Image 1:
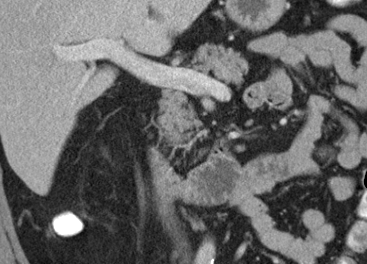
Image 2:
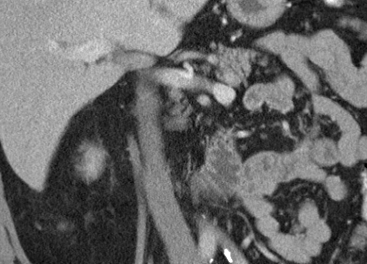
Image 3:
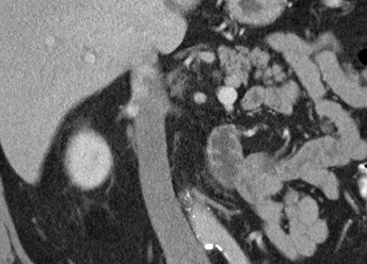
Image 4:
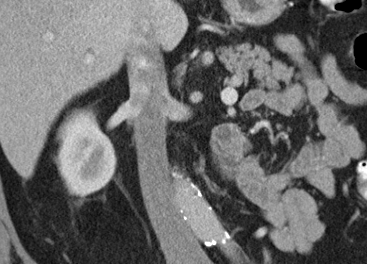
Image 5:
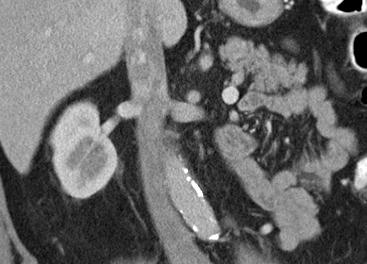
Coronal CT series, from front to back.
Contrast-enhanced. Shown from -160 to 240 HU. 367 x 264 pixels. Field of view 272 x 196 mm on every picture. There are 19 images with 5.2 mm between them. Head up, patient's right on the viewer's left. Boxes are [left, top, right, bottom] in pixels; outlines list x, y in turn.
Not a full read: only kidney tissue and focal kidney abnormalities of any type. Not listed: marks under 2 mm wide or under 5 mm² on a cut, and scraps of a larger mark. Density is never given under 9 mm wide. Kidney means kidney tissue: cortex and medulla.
The right kidney comes into view on image 2. On image 4, right kidney [56, 110, 118, 198]. Images 1 to 5: no focal abnormality recorded.
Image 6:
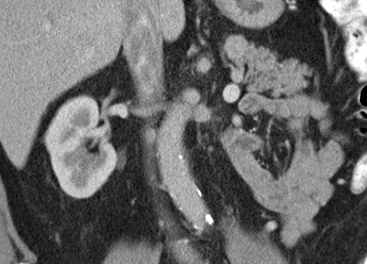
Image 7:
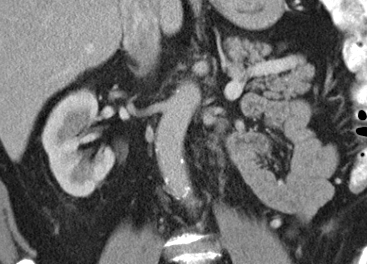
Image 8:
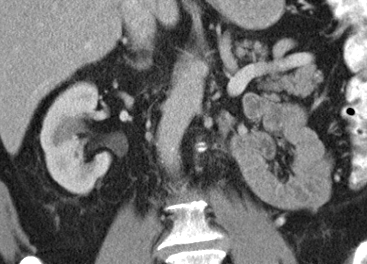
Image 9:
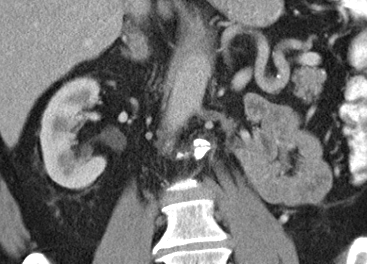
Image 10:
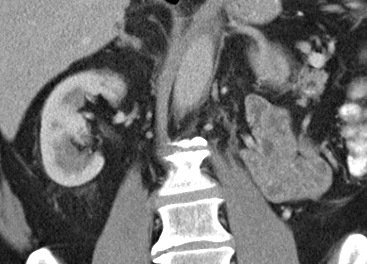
Image 6: right kidney [43, 94, 120, 200]. No focal abnormality is marked on images 6 to 10.
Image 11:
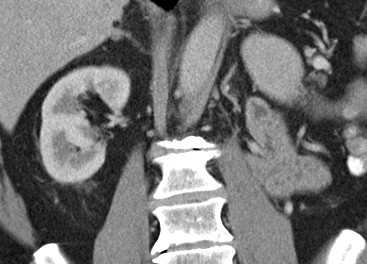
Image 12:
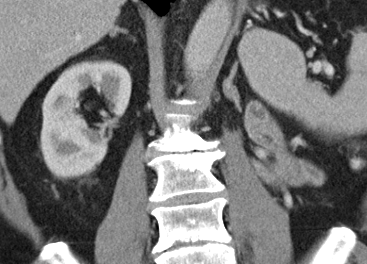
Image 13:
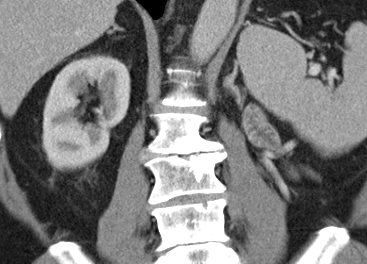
On image 11, right kidney [37, 64, 132, 185]. No focal abnormality is marked on images 11 to 13.
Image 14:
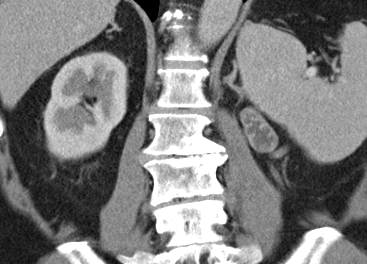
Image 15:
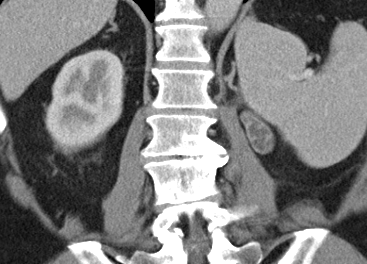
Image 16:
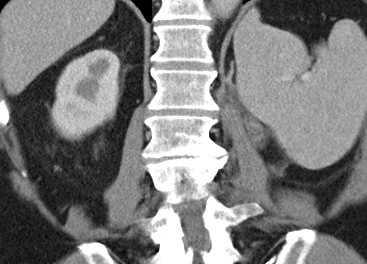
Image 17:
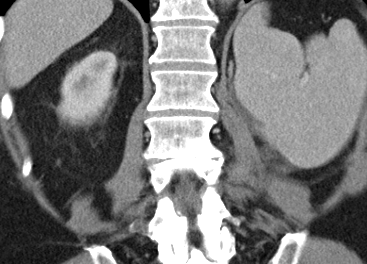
Image 15: right kidney [45, 48, 125, 151]. No focal abnormality is marked on images 14 to 17.
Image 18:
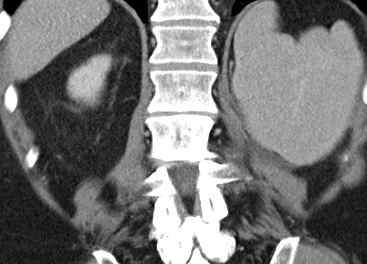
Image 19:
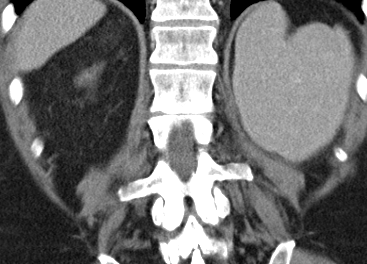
Images 18 to 19: no focal abnormality recorded. Right kidney: last seen on image 18.
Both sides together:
Right kidney: about 13 cm long, about 210 mL of kidney tissue, no marked focal abnormalities.
There is no left kidney.